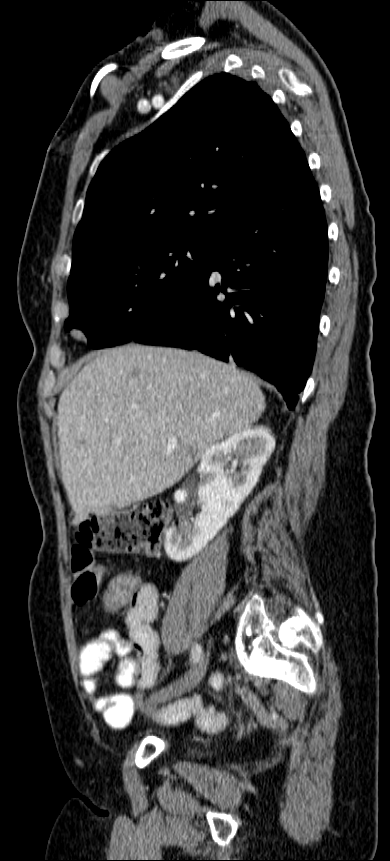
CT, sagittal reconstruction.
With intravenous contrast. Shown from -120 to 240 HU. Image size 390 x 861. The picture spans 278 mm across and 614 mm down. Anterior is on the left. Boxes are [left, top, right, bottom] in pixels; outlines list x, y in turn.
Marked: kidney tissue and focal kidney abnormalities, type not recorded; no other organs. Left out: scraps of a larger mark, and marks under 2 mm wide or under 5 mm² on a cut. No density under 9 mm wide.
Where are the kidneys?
The right renal parenchyma is at [162, 425, 277, 564].
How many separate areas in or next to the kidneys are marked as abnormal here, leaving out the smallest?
None.
The right kidney shows no marked focal lesion here.